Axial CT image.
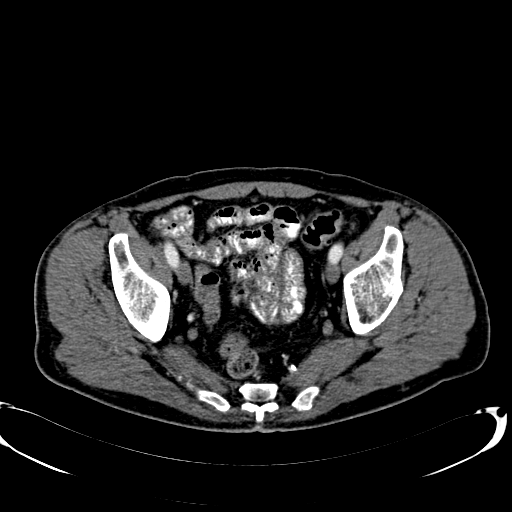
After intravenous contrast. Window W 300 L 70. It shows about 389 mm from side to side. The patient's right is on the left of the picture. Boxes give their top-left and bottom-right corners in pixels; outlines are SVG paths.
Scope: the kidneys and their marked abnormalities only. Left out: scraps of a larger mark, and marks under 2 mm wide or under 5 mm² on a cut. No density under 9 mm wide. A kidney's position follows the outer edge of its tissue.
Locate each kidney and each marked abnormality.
The slice lies below the level of the kidney, by about 13 cm; no kidney tissue is cut.